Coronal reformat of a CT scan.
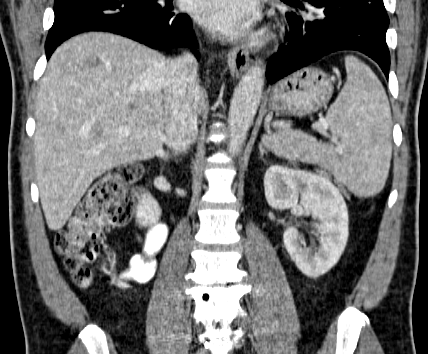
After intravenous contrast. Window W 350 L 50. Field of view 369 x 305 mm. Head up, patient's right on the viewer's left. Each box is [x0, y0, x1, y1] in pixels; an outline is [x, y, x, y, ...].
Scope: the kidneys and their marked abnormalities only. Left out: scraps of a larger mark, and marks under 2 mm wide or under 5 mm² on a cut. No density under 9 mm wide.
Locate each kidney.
The right renal parenchyma is at [133, 191, 162, 228]. The left renal parenchyma is at [262, 162, 350, 281].
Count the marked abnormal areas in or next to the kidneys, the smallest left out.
None.
No abnormality is recorded in either kidney on this cut.